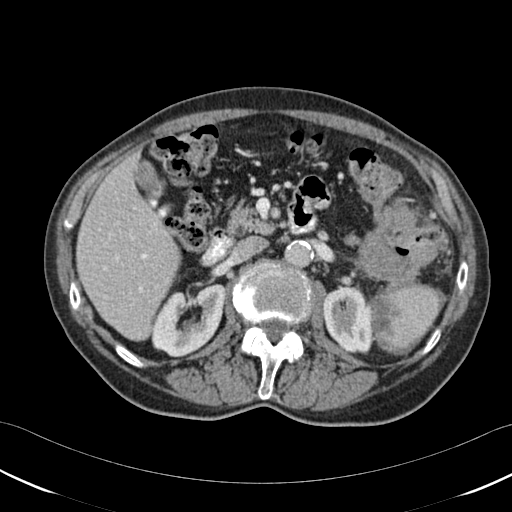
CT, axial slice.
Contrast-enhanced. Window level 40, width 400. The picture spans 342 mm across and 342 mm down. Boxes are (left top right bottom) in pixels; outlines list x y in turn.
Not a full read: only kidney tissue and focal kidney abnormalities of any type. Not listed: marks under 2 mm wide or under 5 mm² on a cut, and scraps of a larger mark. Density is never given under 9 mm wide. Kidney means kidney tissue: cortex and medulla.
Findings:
The right renal parenchyma is at (151 284 228 359). The left renal parenchyma is at (321 285 375 354); the slice crosses its upper pole.
No focal lesion is recorded in either kidney on this cut.